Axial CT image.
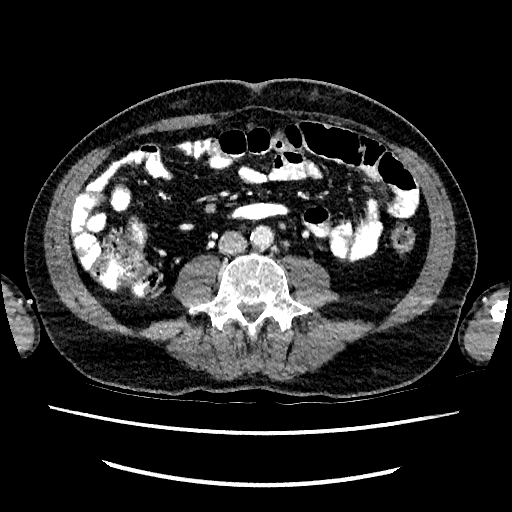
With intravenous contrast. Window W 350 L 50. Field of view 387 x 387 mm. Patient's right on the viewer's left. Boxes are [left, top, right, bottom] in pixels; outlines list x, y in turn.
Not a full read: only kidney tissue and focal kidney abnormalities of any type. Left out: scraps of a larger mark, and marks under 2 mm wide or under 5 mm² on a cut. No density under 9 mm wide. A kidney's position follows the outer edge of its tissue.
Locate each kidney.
The slice lies below the level of the kidney, by less than 3 cm; no kidney tissue is cut.
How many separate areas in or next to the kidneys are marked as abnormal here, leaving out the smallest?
None.